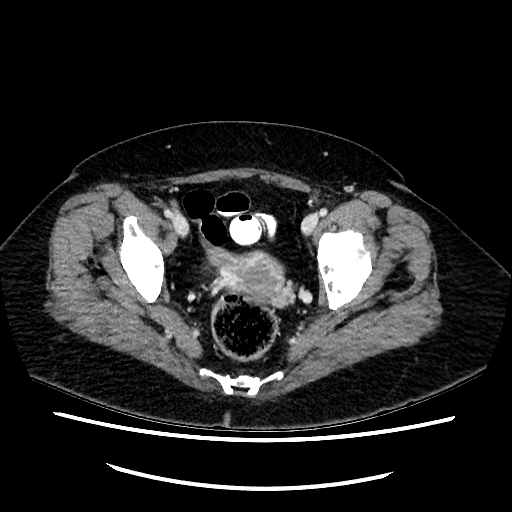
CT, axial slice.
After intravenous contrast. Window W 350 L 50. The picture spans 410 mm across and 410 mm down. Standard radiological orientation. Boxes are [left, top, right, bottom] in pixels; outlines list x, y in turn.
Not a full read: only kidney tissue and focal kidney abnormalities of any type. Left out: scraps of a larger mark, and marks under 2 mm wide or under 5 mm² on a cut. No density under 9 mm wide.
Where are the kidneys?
No kidney is on this slice, which lies about 10 cm below the level of the kidneys.
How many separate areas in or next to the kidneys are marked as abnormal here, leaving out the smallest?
None.